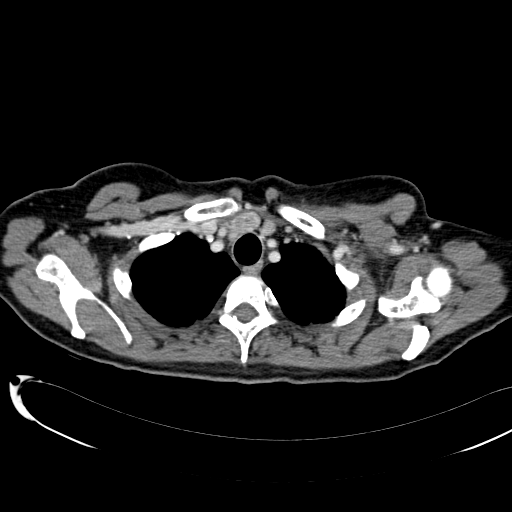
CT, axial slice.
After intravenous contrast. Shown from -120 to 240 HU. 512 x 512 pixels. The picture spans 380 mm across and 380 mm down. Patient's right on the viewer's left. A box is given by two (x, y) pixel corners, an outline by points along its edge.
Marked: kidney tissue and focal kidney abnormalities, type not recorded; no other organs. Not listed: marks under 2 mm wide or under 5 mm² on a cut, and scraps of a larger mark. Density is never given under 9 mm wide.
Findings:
The slice lies above the level of the kidneys, by roughly 23 cm; no kidney tissue is cut.